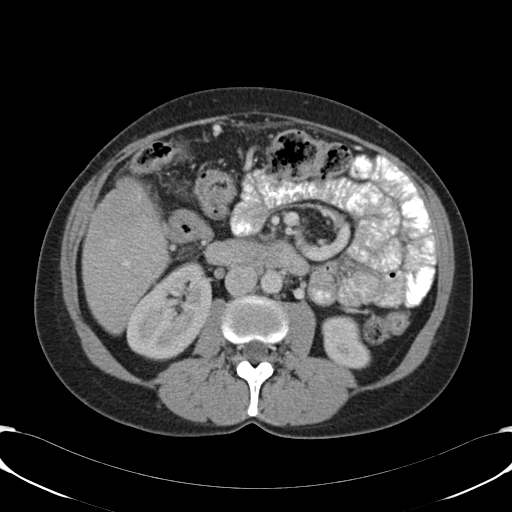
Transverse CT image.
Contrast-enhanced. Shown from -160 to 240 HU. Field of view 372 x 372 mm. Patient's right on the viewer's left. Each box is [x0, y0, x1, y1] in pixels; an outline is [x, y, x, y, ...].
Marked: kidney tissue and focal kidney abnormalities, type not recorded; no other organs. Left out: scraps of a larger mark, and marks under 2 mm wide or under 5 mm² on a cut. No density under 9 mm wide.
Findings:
The right renal parenchyma is at [124, 260, 214, 363]. Left kidney [320, 315, 373, 370], at the level of its lower pole.
No focal abnormality is marked in either kidney on this image.